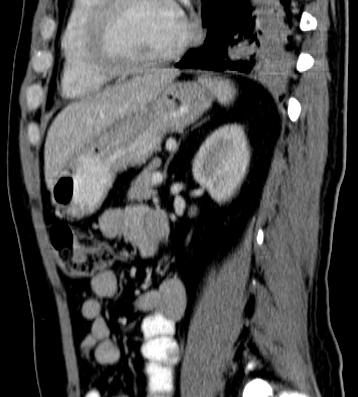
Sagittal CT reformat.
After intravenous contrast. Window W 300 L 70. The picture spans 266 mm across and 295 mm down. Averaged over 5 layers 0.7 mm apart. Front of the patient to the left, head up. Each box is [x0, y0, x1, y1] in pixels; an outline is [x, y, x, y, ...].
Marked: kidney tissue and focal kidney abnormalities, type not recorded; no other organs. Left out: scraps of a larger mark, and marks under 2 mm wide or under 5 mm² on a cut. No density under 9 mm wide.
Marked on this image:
Left kidney tissue: [191, 121, 252, 204].
No focal abnormality is marked in the left kidney on this image.